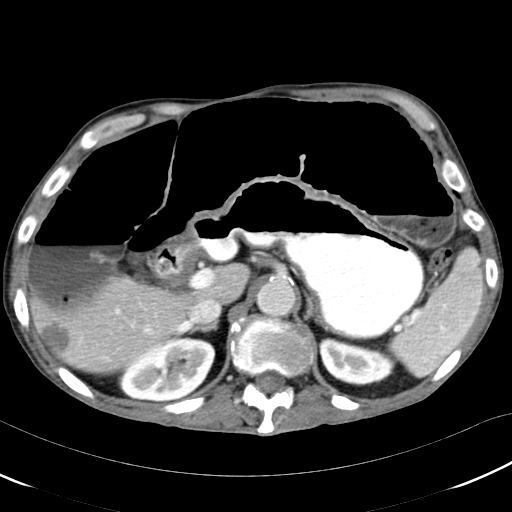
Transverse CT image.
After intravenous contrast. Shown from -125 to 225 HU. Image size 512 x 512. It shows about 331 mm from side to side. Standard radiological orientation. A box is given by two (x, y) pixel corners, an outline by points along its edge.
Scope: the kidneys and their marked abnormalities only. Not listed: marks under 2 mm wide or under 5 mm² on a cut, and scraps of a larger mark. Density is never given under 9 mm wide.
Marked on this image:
Right kidney tissue: outline (175, 340) (190, 340) (207, 343) (214, 350) (215, 359) (211, 365) (210, 371) (200, 386) (180, 399) (170, 401) (139, 399) (129, 395) (122, 385) (123, 374) (129, 364) (145, 354) (149, 353) (153, 349). Left kidney tissue: outline (325, 339) (331, 339) (339, 343) (345, 343) (361, 348) (366, 351) (371, 351) (382, 356) (391, 366) (390, 374) (380, 381) (375, 381) (372, 383) (346, 383) (338, 380) (332, 376) (322, 361) (320, 345), at the level of its upper pole.
No lesion is recorded in either kidney on this cut.